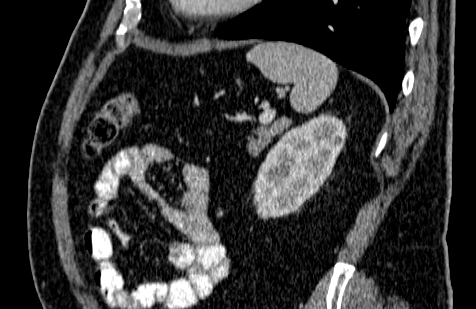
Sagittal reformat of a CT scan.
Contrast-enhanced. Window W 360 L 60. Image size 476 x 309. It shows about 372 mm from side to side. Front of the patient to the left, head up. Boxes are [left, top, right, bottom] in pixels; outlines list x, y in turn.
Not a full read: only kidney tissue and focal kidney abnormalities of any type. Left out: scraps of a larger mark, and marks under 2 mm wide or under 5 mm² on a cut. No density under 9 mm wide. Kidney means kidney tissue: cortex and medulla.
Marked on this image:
Left kidney [253, 111, 348, 221].